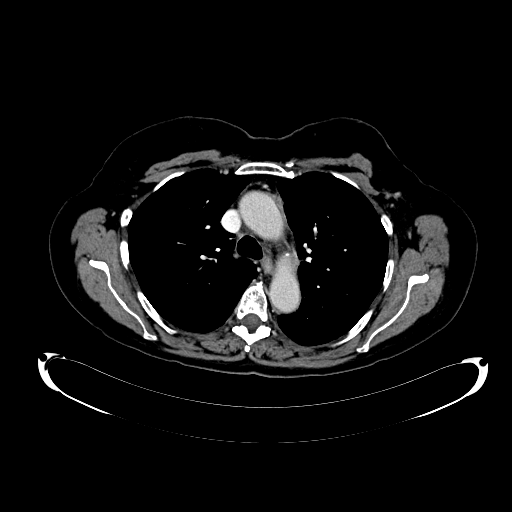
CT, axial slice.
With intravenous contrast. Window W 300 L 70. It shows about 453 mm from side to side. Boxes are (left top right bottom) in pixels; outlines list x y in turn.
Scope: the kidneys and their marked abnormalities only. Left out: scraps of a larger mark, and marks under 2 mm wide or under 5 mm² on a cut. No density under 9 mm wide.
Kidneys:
The slice lies above the level of the kidneys, by about 19 cm; no kidney tissue is cut.